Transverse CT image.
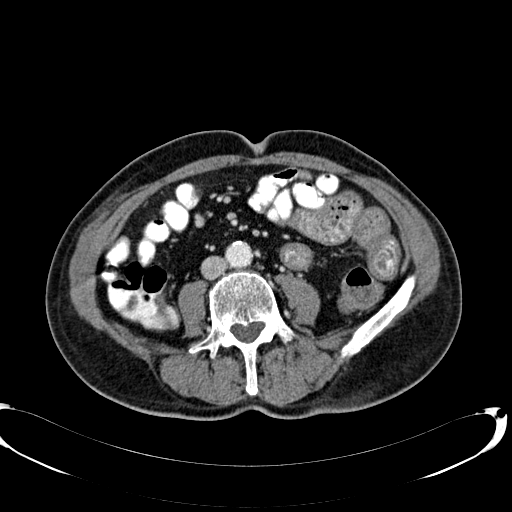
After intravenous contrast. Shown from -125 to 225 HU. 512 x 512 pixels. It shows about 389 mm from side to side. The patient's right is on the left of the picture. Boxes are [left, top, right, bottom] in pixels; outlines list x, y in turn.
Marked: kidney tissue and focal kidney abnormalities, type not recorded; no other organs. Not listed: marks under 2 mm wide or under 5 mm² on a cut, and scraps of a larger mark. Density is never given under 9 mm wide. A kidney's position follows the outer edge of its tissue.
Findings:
This slice is less than 3 cm below the level of the kidney and shows no kidney.